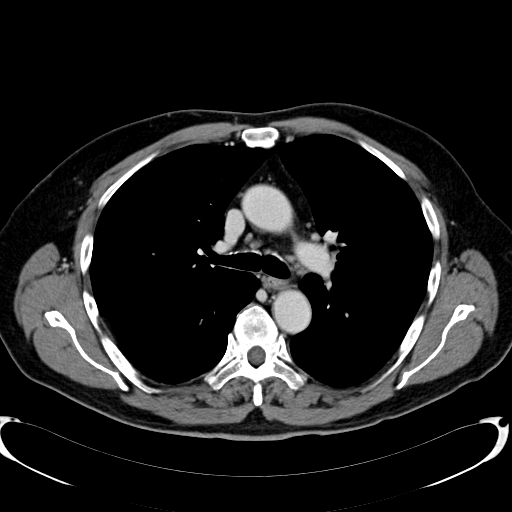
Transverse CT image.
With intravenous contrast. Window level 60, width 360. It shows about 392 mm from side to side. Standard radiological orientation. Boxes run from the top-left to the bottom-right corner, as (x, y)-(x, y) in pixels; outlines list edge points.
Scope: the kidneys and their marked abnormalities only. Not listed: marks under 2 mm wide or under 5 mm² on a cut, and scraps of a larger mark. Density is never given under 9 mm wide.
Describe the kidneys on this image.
This slice is roughly 17 cm above the level of the kidneys and shows no kidney.